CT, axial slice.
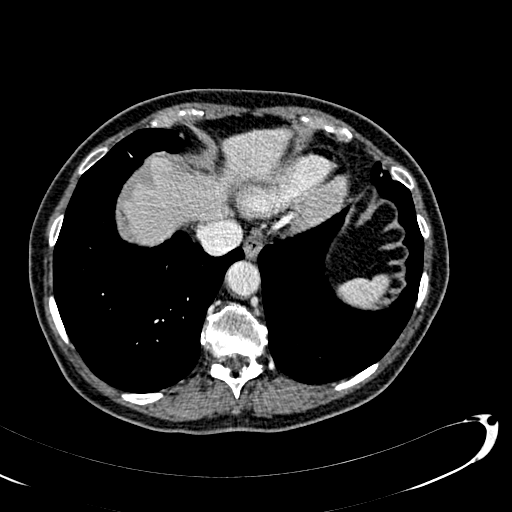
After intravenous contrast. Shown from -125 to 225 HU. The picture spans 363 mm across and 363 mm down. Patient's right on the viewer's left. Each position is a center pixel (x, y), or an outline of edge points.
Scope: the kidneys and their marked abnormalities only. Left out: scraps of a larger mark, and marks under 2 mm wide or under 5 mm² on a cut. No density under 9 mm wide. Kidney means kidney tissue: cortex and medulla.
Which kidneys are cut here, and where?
This slice is roughly 5 cm above the level of the kidneys and shows no kidney.
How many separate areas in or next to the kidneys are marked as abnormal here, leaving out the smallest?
None.